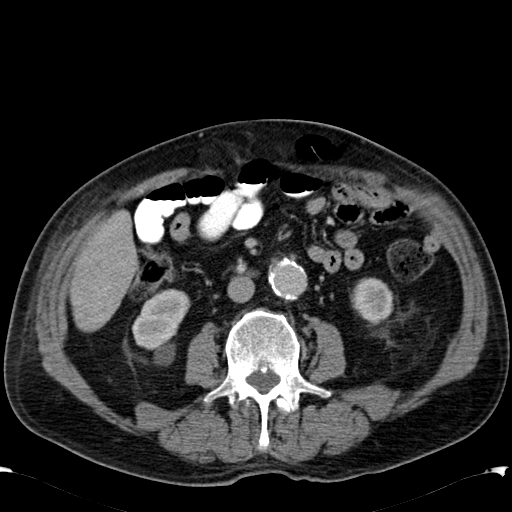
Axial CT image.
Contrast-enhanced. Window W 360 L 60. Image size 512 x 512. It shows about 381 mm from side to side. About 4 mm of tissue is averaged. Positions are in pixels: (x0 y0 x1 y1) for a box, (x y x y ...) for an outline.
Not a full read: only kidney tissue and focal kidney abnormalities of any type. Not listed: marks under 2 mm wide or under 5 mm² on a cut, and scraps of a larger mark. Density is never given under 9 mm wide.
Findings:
Right kidney tissue: outline (167 289 176 289 184 292 188 298 188 309 180 326 171 338 170 342 166 342 156 350 144 349 134 341 133 324 141 313 142 307 146 301); the slice crosses its lower pole. Left kidney (351 277 396 327); the slice crosses its lower pole.
Focal abnormality of the right kidney, posterior part, 18 by 15 mm, at (153 342 176 367); about 20 HU inside, close to water in density.
The left kidney shows no marked focal abnormality here.